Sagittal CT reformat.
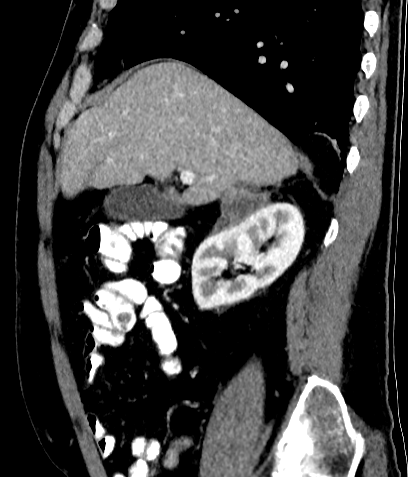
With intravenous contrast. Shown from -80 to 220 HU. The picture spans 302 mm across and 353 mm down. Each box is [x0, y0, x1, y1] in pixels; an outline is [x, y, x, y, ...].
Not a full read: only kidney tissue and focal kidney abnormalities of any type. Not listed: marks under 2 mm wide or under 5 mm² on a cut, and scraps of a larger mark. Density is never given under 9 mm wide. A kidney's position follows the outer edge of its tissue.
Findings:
Right kidney tissue: outline [278, 203, 285, 203, 296, 207, 304, 223, 304, 240, 300, 247, 300, 251, 291, 266, 268, 287, 260, 289, 249, 299, 243, 300, 236, 304, 227, 305, 216, 309, 201, 310, 196, 303, 192, 288, 192, 260, 197, 248, 209, 236, 215, 235, 220, 231, 238, 223, 263, 207].
5.3 x 2.8 cm mass next to the right kidney, outline [234, 185, 242, 185, 246, 186, 251, 190, 269, 193, 271, 194, 270, 202, 267, 206, 247, 218, 212, 235, 211, 233, 213, 227, 222, 213, 223, 194, 228, 186]; probably adrenal; mean about 50 HU, lower than the kidney tissue beside it (about 175 HU).